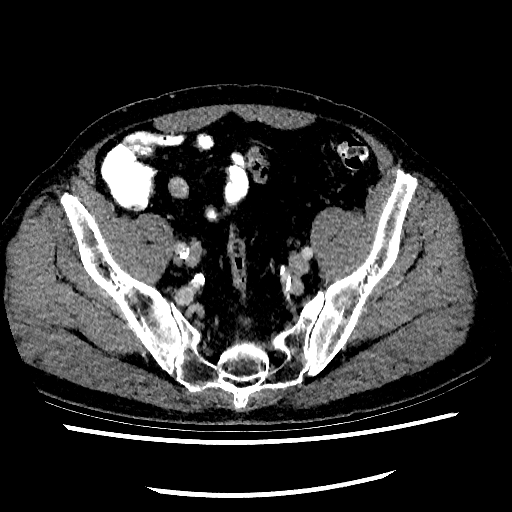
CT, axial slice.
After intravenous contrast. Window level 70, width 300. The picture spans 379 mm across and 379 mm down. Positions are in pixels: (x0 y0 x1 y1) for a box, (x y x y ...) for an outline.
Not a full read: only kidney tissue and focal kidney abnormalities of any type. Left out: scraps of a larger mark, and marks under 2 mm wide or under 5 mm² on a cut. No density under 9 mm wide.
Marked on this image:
The slice lies below the level of the kidneys, by roughly 12 cm; no kidney tissue is cut.